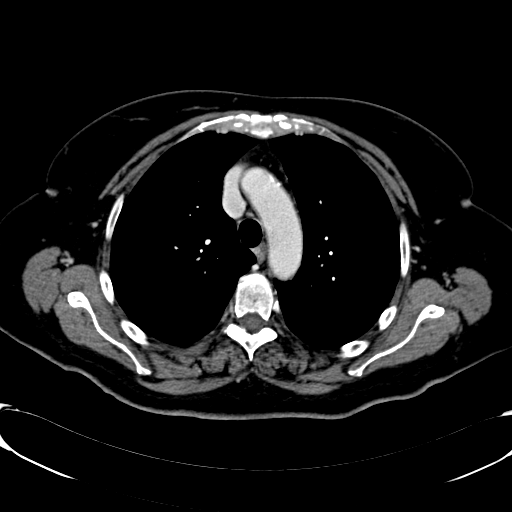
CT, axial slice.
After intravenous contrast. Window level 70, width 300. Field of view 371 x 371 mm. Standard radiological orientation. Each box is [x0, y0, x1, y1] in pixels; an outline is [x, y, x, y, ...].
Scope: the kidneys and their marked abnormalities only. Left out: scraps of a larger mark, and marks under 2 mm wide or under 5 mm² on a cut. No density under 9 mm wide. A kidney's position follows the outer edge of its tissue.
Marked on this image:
The slice lies above the level of the kidneys, by roughly 17 cm; no kidney tissue is cut.